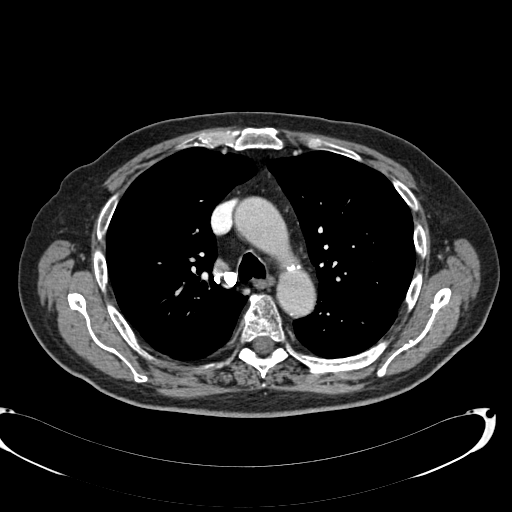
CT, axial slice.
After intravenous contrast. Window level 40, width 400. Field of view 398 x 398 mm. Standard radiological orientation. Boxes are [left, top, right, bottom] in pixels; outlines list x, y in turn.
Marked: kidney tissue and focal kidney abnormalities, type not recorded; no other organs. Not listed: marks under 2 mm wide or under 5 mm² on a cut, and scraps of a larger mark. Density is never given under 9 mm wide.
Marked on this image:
No kidney is on this slice, which lies roughly 18 cm above the level of the kidneys.